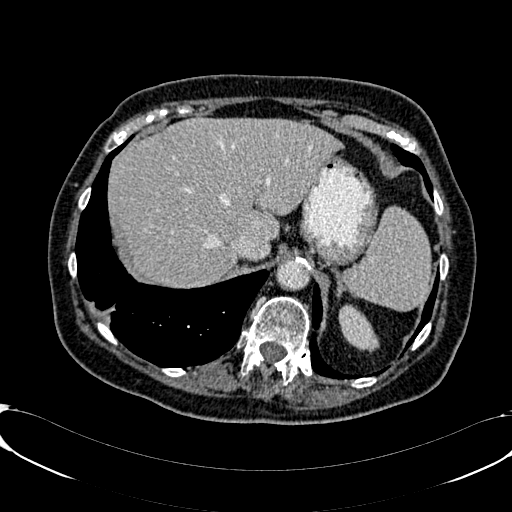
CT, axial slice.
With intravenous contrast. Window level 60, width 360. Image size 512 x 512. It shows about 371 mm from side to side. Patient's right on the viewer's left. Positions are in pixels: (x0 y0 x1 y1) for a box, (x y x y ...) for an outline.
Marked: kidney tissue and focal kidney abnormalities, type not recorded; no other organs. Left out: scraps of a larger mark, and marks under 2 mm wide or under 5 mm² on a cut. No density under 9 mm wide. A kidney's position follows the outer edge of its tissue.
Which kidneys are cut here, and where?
No right kidney on this image. The left renal parenchyma is at (337 302 381 354), at the level of its upper pole.
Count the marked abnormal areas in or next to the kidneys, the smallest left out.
None.
The left kidney shows no marked lesion here.